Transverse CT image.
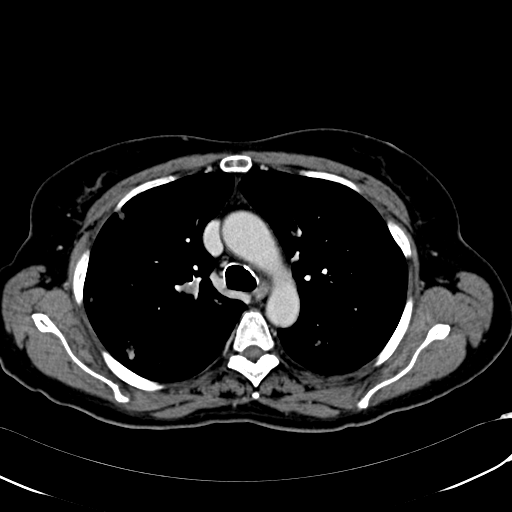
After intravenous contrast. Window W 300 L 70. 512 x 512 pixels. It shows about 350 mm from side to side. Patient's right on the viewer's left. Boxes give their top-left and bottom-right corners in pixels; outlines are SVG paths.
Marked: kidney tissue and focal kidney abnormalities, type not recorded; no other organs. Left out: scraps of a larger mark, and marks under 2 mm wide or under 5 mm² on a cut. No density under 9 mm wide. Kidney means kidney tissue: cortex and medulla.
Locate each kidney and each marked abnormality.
This slice is roughly 19 cm above the level of the kidneys and shows no kidney.